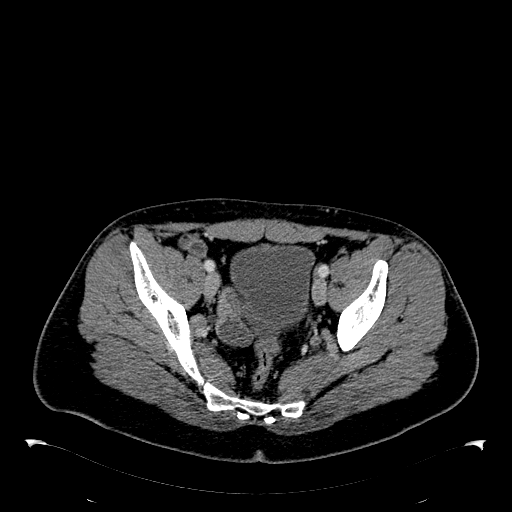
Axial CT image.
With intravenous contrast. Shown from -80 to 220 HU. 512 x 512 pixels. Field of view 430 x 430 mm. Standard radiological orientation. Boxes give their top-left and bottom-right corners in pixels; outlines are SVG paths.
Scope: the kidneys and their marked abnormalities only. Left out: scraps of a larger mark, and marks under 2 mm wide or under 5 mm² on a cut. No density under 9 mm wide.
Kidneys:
The slice lies below the level of the kidneys, by roughly 15 cm; no kidney tissue is cut.